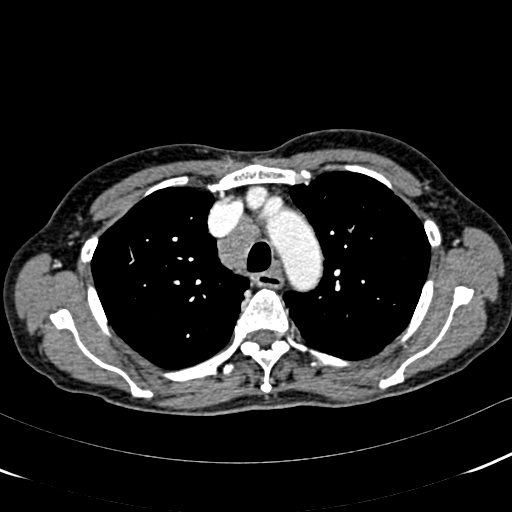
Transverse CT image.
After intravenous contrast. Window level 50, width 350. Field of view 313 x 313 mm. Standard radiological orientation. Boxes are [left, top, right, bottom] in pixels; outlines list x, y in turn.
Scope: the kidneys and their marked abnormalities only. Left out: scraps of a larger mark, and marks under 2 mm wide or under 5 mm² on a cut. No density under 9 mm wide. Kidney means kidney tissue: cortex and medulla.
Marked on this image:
No kidney is on this slice, which lies about 17 cm above the level of the kidneys.